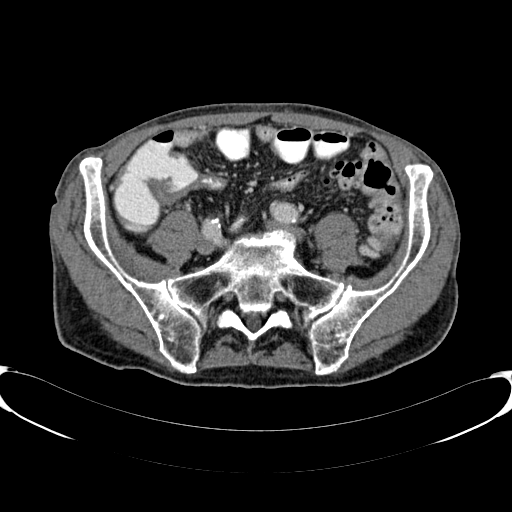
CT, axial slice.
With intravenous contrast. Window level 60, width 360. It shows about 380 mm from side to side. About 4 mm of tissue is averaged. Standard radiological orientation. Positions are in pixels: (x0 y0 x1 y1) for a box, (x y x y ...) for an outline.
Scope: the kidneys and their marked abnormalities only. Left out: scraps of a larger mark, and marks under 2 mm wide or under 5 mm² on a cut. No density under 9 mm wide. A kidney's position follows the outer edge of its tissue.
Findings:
No kidney is on this slice, which lies about 10 cm below the level of the kidneys.